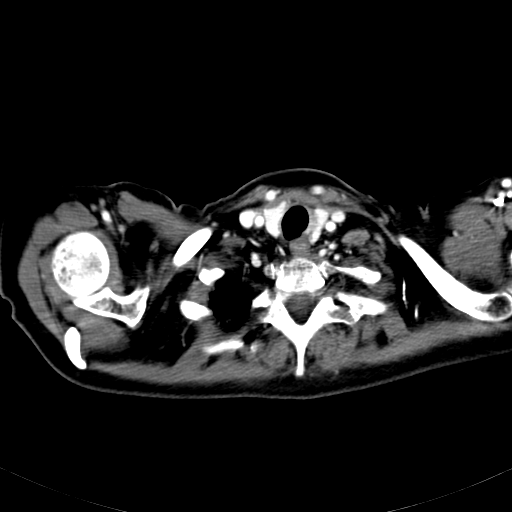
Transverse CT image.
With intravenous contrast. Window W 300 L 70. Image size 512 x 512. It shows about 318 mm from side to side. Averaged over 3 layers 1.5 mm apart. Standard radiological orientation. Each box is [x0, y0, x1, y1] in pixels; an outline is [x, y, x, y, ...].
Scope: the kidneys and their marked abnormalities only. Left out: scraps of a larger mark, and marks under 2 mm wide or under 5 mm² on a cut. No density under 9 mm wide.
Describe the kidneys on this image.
The slice lies above the level of the kidneys, by roughly 24 cm; no kidney tissue is cut.